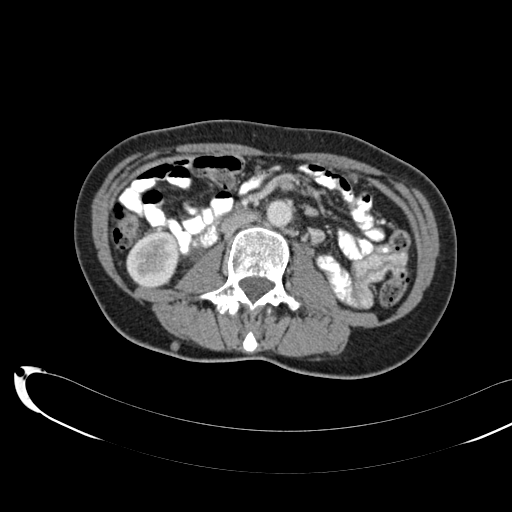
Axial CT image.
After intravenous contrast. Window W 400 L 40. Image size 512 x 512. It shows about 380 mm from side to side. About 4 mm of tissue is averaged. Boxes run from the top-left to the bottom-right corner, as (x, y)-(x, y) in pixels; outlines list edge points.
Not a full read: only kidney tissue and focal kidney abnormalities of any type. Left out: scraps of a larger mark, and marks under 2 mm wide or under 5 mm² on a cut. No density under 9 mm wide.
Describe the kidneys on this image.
The right renal parenchyma is at (125, 230)-(180, 289); the slice crosses its lower pole. No left kidney on this image.
No lesion is recorded in the right kidney on this cut.